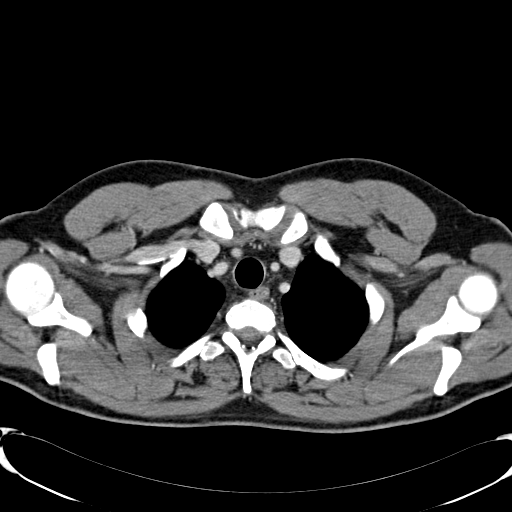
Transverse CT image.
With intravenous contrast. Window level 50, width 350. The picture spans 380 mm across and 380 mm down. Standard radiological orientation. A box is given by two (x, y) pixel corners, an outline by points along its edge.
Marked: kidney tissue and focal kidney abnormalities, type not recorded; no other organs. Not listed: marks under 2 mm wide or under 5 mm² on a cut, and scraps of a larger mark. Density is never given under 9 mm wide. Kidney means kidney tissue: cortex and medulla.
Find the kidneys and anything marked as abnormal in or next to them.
No kidney is on this slice, which lies about 23 cm above the level of the kidneys.